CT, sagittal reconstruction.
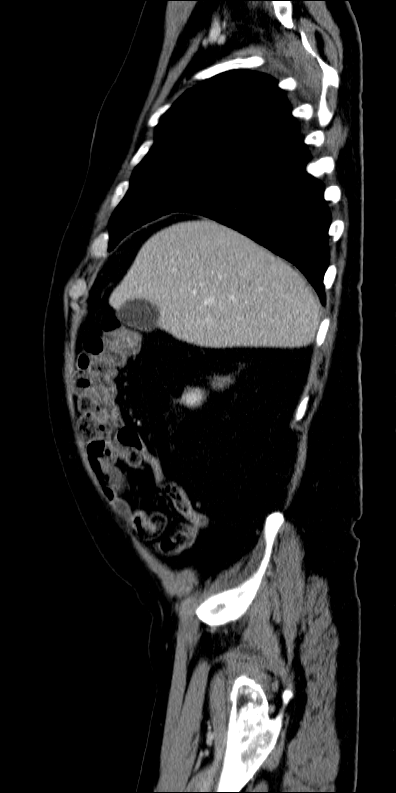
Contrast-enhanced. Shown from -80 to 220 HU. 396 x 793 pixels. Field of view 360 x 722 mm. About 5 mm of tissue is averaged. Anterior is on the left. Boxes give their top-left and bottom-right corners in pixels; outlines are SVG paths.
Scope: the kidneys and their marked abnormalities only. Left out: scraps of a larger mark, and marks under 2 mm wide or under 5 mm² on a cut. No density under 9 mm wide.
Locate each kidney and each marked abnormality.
Right kidney tissue: in two parts, outline M189 389H200L205 394L201 405L189 406L183 402V393Z and outline M223 379H229V383L222 390H214L212 388L213 381H221Z.
No focal lesion is recorded in the right kidney on this cut.